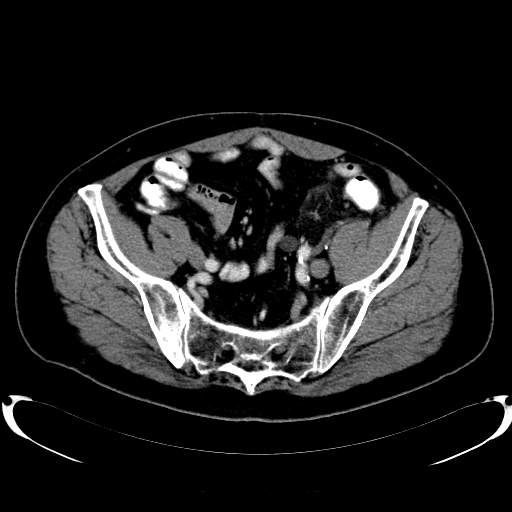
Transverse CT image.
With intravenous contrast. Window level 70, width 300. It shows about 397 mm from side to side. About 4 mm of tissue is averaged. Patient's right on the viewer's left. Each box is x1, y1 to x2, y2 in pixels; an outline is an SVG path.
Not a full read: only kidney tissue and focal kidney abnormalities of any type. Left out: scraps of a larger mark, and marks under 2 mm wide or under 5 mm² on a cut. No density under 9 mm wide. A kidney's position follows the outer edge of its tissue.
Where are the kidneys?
The slice lies below the level of the kidneys, by roughly 9 cm; no kidney tissue is cut.
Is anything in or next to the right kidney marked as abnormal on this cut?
No.
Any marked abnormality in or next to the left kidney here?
No.